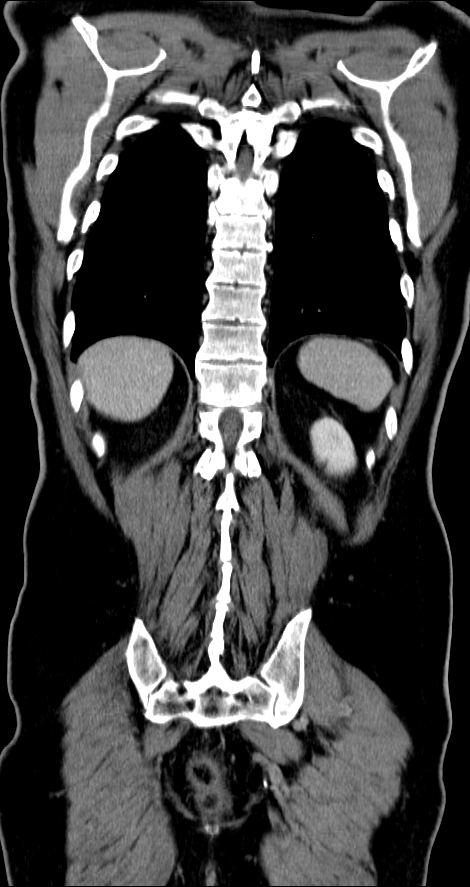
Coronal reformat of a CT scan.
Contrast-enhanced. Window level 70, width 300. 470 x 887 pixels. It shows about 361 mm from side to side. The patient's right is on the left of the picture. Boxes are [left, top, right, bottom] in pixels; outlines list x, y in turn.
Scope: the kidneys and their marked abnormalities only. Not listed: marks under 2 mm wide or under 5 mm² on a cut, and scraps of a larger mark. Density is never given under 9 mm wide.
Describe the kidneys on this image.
No right kidney on this image. Left kidney [308, 414, 359, 478].
No focal abnormality is recorded in the left kidney on this cut.